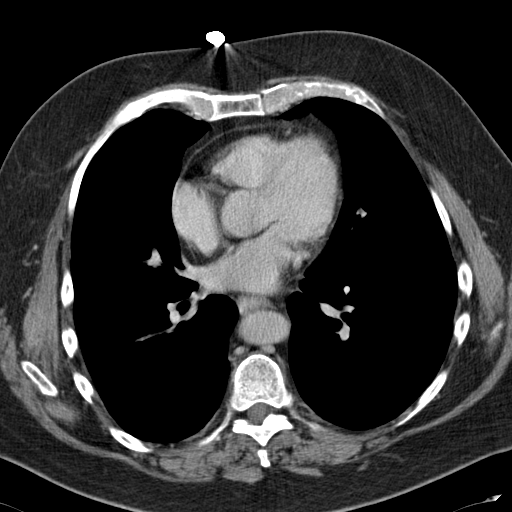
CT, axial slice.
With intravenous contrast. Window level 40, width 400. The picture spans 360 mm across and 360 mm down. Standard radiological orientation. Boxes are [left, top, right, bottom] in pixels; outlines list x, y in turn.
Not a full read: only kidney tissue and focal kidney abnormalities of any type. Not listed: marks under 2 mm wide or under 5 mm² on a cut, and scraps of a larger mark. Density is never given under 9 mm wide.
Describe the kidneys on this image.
This slice is about 12 cm above the level of the kidneys and shows no kidney.